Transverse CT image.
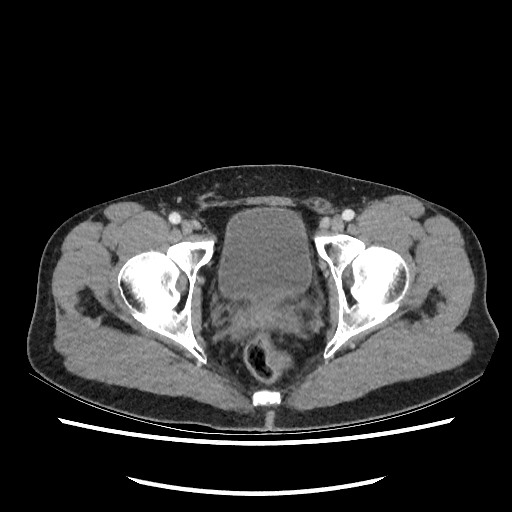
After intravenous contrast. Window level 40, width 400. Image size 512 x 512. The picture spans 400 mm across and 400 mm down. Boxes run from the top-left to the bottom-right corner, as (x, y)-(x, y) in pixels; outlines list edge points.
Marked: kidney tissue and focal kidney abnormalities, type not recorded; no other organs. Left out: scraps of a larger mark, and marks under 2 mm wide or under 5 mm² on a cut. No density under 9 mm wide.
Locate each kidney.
This slice is about 18 cm below the level of the kidneys and shows no kidney.
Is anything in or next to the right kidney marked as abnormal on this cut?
No.
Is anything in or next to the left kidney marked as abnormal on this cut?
No.